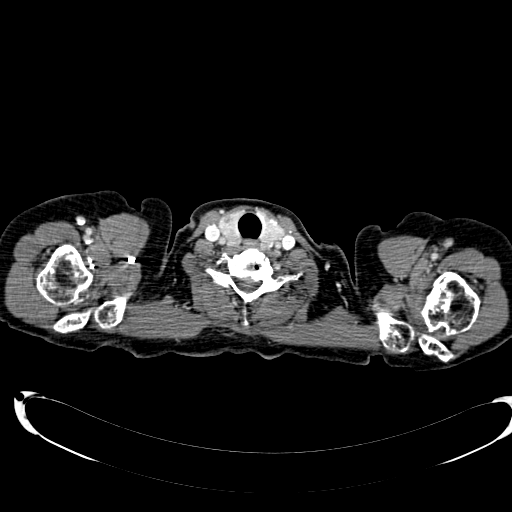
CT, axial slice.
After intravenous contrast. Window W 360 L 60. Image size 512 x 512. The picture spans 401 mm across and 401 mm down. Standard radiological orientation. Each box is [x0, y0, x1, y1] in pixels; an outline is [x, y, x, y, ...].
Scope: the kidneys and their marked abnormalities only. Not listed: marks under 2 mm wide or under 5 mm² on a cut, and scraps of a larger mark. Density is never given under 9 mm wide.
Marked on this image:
This slice is roughly 30 cm above the level of the kidneys and shows no kidney.